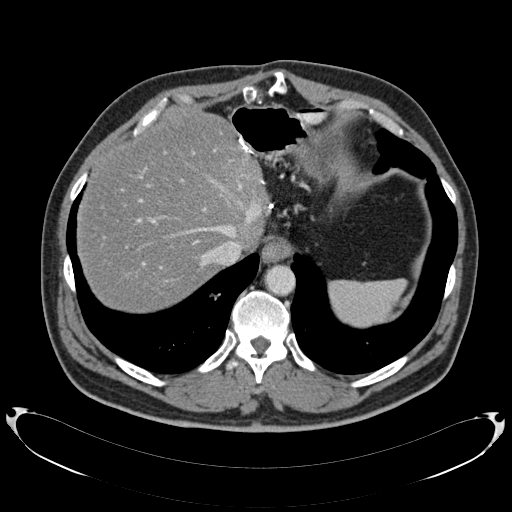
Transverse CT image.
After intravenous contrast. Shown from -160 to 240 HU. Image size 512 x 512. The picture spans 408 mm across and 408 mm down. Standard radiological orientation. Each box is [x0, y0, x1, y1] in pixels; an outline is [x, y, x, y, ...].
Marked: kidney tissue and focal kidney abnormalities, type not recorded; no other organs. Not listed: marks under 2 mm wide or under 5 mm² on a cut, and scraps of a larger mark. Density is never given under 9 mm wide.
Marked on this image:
This slice is about 7 cm above the level of the kidneys and shows no kidney.